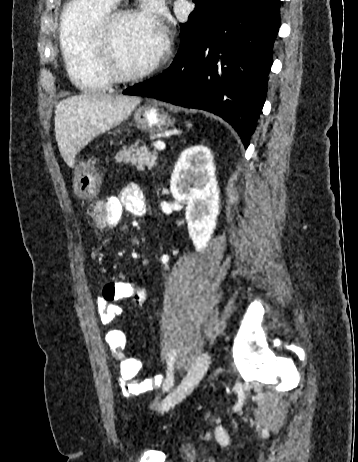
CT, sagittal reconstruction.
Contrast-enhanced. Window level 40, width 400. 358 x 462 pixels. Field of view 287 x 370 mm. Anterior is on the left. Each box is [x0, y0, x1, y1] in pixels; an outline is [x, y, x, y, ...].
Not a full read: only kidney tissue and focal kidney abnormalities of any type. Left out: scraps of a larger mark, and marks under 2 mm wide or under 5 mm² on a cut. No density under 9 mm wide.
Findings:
The left renal parenchyma is at [168, 143, 221, 251].
No focal lesion is recorded in the left kidney on this cut.